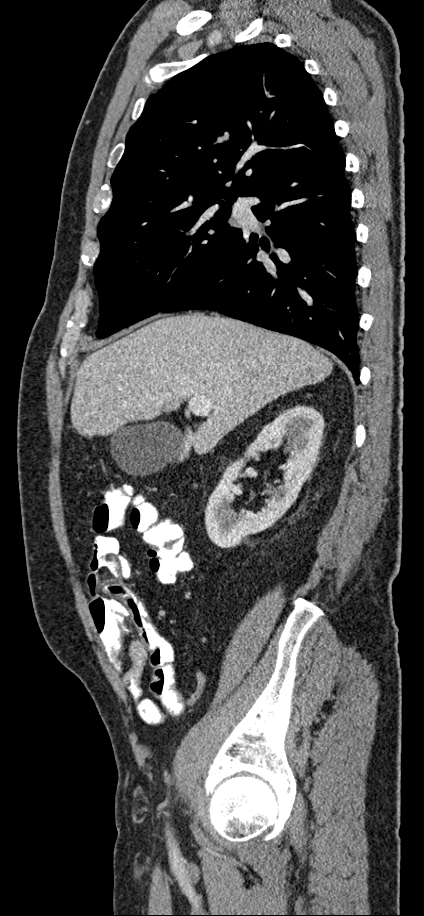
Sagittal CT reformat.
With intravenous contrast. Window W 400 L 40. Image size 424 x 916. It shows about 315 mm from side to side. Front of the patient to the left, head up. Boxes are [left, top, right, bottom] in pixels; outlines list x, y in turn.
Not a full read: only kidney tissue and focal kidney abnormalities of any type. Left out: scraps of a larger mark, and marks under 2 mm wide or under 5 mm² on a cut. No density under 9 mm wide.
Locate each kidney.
Right kidney tissue: outline [295, 407, 314, 408, 322, 416, 324, 423, 322, 443, 319, 448, 318, 459, 312, 470, 310, 478, 304, 484, 296, 500, 293, 502, 291, 507, 284, 514, 284, 516, 272, 526, 261, 532, 249, 536, 236, 547, 217, 547, 211, 541, 205, 525, 206, 507, 209, 503, 211, 495, 219, 484, 226, 470, 230, 466, 237, 465, 237, 474, 231, 481, 230, 486, 230, 490, 234, 495, 234, 503, 232, 505, 234, 511, 238, 513, 242, 509, 256, 513, 267, 505, 267, 501, 274, 492, 271, 488, 280, 486, 284, 481, 284, 465, 291, 455, 287, 449, 288, 439, 285, 438, 283, 443, 279, 447, 273, 447, 268, 450, 260, 450, 253, 456, 249, 456, 248, 451, 257, 440, 258, 435, 266, 425, 272, 422, 283, 412].
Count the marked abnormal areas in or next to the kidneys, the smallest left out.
None.
The right kidney shows no marked focal abnormality here.